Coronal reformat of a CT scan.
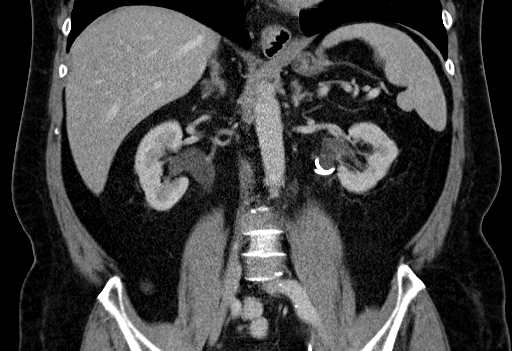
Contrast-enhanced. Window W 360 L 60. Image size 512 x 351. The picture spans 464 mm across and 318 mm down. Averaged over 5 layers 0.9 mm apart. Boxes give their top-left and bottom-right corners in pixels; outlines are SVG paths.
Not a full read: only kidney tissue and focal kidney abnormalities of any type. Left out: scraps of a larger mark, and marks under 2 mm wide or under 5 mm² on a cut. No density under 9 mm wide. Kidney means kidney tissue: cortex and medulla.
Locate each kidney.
Right kidney x1=133 y1=119 x2=190 y2=213. Left kidney tissue: x1=335 y1=120 x2=400 y2=194.
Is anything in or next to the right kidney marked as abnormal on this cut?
No. No lesion is recorded in the right kidney on this cut.
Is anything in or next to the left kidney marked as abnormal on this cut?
No. No focal abnormality is marked in the left kidney on this image.